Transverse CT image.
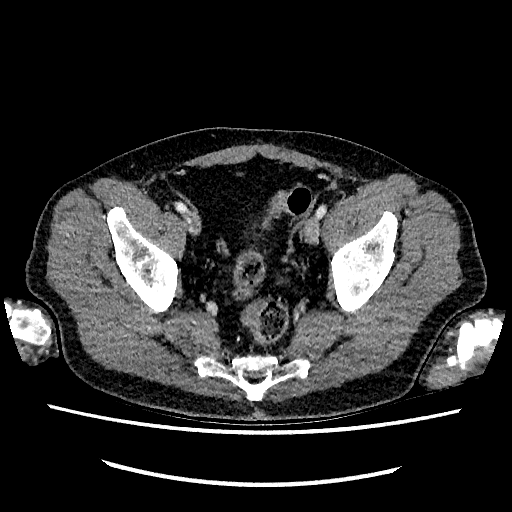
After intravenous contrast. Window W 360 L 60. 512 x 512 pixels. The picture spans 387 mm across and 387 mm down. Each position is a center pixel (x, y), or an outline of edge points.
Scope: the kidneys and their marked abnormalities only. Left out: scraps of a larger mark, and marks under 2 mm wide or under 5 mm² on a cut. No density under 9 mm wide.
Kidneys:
This slice is roughly 14 cm below the level of the kidney and shows no kidney.